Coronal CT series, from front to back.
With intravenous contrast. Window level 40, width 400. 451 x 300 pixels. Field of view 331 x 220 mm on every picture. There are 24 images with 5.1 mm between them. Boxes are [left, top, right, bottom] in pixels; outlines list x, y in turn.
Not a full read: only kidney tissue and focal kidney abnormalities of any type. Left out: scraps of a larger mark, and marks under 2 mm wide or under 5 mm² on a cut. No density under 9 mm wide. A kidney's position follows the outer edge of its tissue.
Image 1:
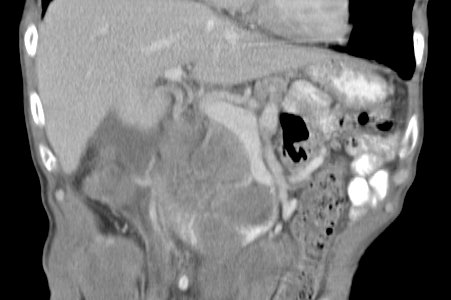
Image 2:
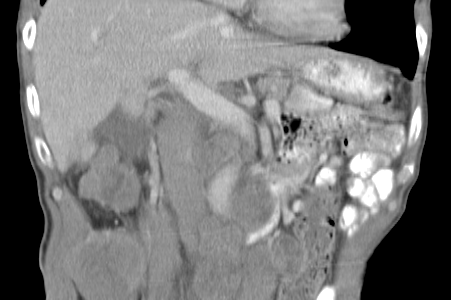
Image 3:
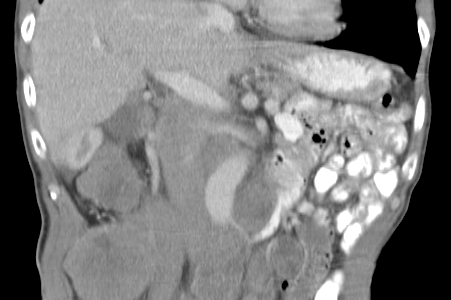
The right kidney comes into view on image 2. Images 1 to 3: no focal lesion recorded.
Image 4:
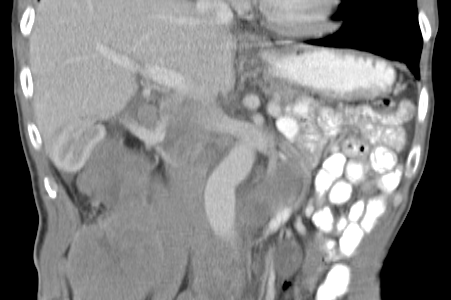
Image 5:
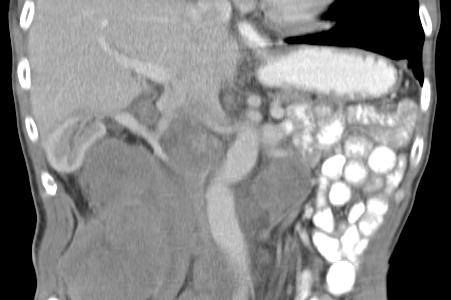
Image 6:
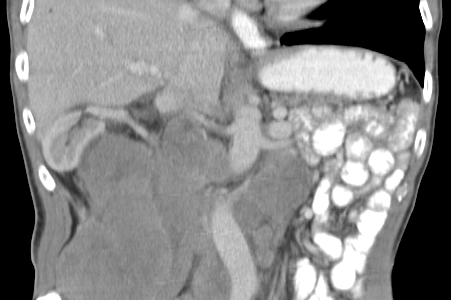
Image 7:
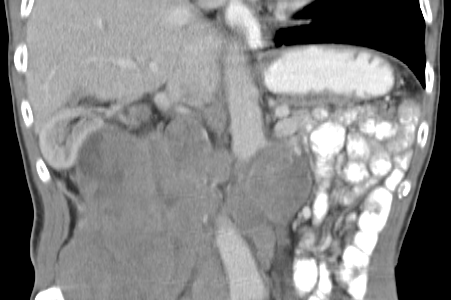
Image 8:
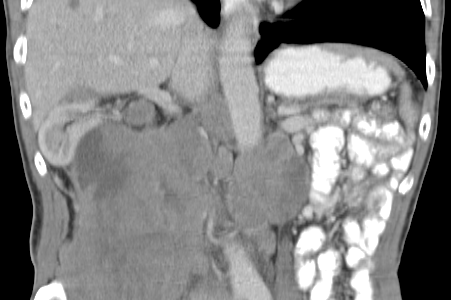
On image 4, right kidney [47, 115, 108, 180]. Images 4 to 8: no focal lesion recorded.
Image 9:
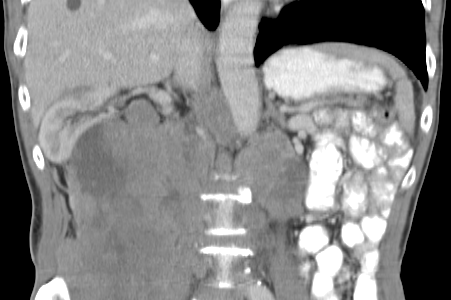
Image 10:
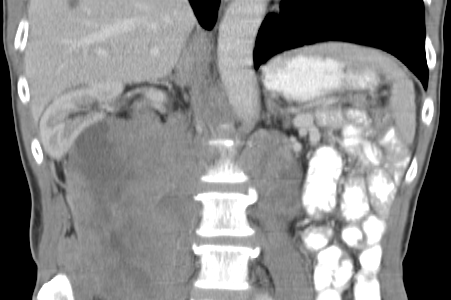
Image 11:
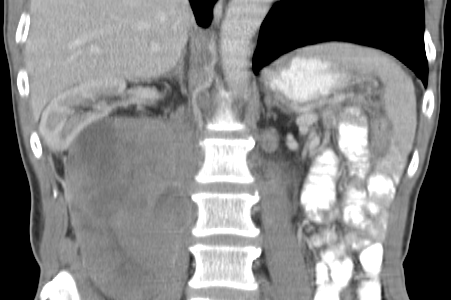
On image 10, right kidney [37, 78, 124, 161]. No focal lesion is marked on images 9 to 11.
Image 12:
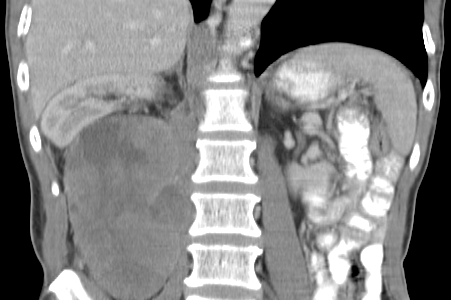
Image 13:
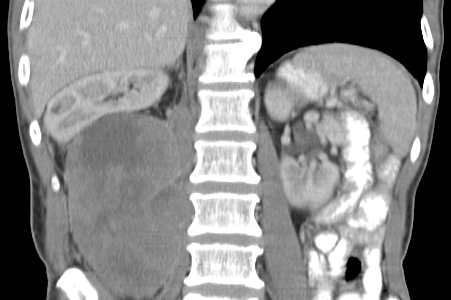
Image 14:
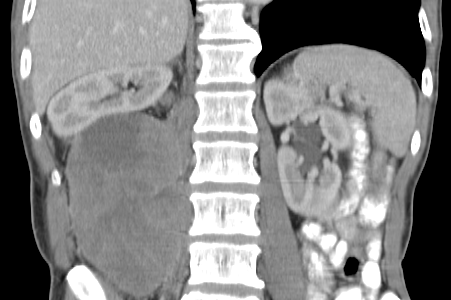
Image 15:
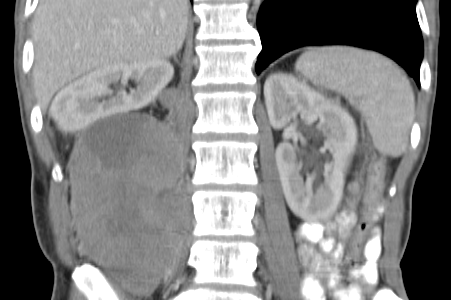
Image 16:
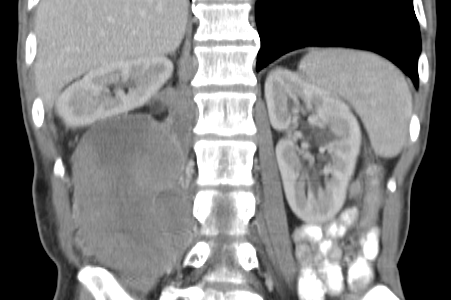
Left kidney: first seen on image 12. Image 14: right kidney [46, 61, 174, 139]. 8 by 6 mm focal lesion of the right kidney, seen on image 13, [50, 102, 62, 115].
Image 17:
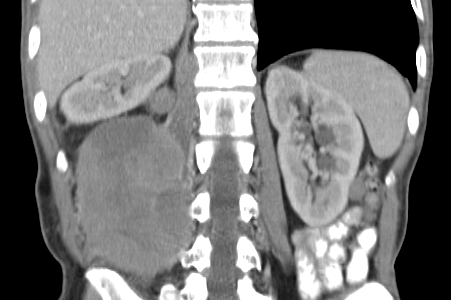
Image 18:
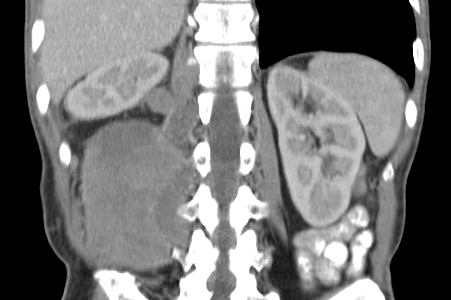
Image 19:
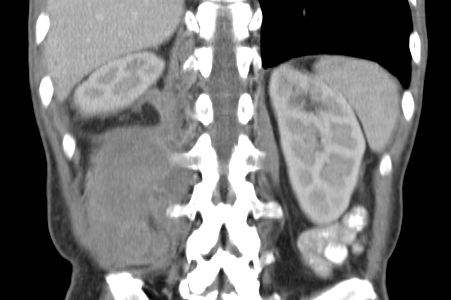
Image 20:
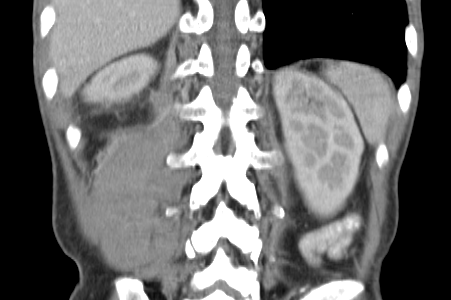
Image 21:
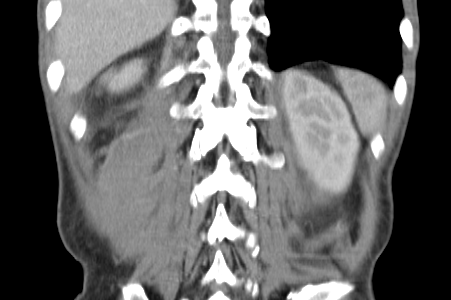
On image 18, right kidney [62, 49, 170, 122] and left kidney [266, 63, 368, 229]. No focal lesion is marked on images 17 to 21. Right kidney: last seen on image 21.
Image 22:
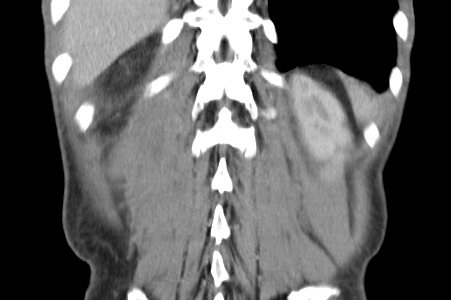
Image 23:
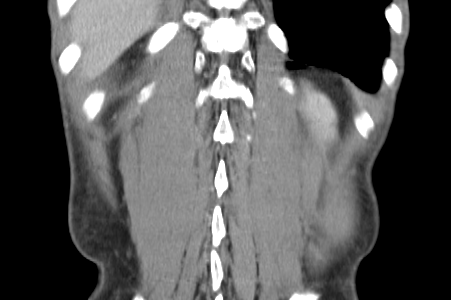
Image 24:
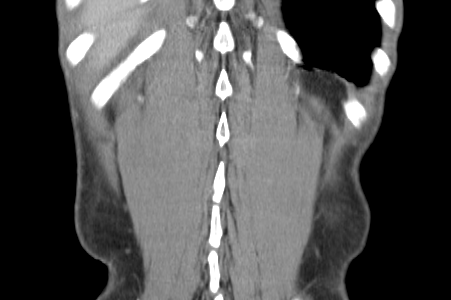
On image 22, left kidney [288, 72, 354, 174]. Images 22 to 24: no focal lesion recorded. The left kidney ends on image 23.
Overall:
Right kidney: about 180 mL of kidney tissue, one marked focal lesion.
The left kidney measures about 12 cm from pole to pole (tissue volume about 200 mL), with no marked focal lesions.